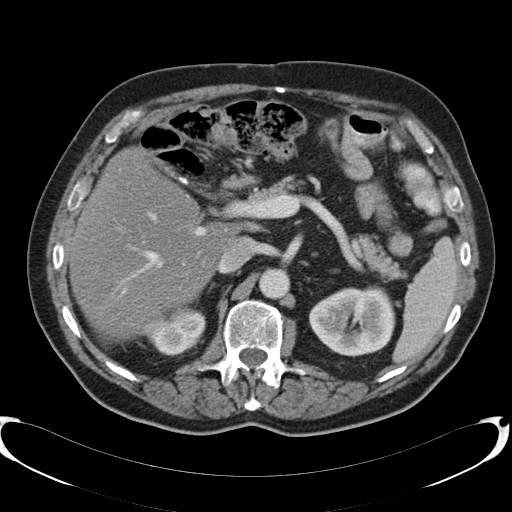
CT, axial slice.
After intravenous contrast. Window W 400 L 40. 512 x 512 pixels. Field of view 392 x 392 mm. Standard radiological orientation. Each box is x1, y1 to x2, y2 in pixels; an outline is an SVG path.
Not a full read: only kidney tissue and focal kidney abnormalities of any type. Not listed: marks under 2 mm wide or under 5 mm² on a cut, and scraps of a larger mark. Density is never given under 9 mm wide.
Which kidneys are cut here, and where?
Right kidney tissue: outline M180 311H192L201 313L204 316L205 320L204 332L201 334L199 341L189 349L185 350L183 353L174 355L163 354L153 344L152 339L149 337L148 332L160 319L170 321Z, cut through its upper third. Left kidney tissue: outline M370 287H377L378 289L383 290L391 300L394 313V325L391 340L388 342L387 345L382 347L380 350L375 351L374 353L361 354L356 356H346L345 354H340L330 349L313 332L310 321V313L312 308L321 300L336 293L337 291L344 289L366 290Z, at the level of its upper third.
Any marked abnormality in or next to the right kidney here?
No. No focal abnormality is recorded in the right kidney on this cut.
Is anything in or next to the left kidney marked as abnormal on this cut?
No. No focal abnormality is recorded in the left kidney on this cut.